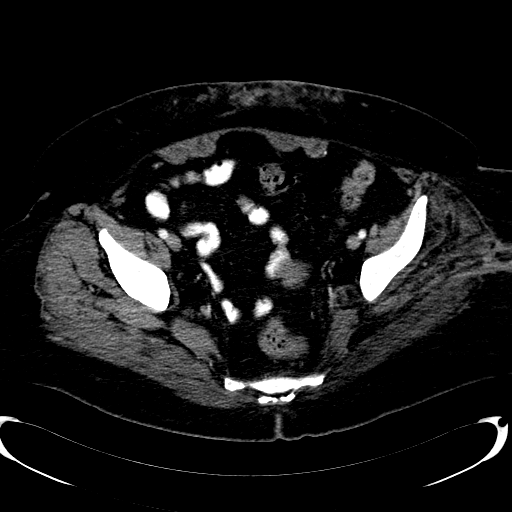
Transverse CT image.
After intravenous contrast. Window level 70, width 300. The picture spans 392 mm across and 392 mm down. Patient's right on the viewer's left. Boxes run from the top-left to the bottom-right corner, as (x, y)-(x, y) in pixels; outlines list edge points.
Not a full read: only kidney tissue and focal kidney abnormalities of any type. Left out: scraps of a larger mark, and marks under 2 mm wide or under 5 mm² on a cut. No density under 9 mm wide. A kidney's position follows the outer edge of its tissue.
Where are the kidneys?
This slice is roughly 14 cm below the level of the kidneys and shows no kidney.
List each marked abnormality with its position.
None.